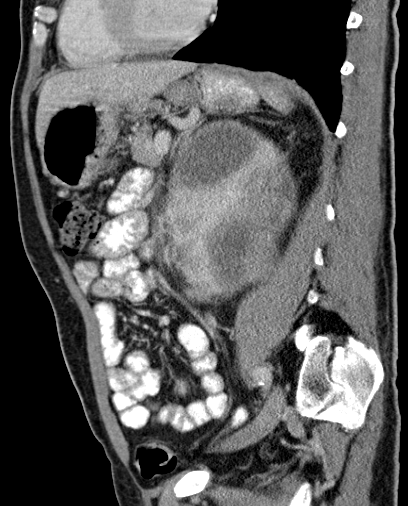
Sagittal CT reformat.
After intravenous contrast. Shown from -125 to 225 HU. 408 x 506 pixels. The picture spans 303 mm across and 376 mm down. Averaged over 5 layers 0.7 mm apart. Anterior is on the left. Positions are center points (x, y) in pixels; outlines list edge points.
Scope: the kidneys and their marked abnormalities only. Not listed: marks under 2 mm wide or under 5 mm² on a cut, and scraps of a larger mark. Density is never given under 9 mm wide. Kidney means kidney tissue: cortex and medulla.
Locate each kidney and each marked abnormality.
Left kidney tissue: outline (262, 142) (268, 143) (288, 163) (296, 178) (302, 196) (301, 205) (298, 211) (281, 228) (279, 232) (271, 267) (262, 274) (249, 288) (227, 298) (208, 298) (191, 286) (186, 285) (178, 274) (176, 267) (174, 243) (161, 224) (165, 209) (160, 198) (165, 180) (167, 178) (172, 178) (177, 183) (188, 188) (203, 188) (215, 185) (238, 172) (249, 161) (252, 160) (255, 157) (257, 150).
- The left kidney has a lesion of 7.3 x 4.3 cm, anterior part, outline (214, 123) (236, 123) (256, 133) (262, 139) (262, 144) (258, 149) (255, 158) (239, 172) (216, 185) (204, 188) (186, 188) (176, 183) (169, 175) (173, 158) (179, 150) (180, 145) (187, 139) (200, 133) (207, 126); about 30 HU inside, lower than the kidney tissue beside it (about 95 HU).
- The left kidney has a lesion of 4.9 x 4.1 cm, outline (219, 216) (241, 216) (253, 218) (253, 230) (250, 237) (250, 241) (248, 245) (239, 252) (239, 258) (247, 270) (247, 273) (241, 278) (222, 277) (218, 275) (216, 272) (214, 260) (207, 244) (207, 235) (213, 225) (215, 218); average density 35 HU, hypodense to the adjacent parenchyma (75 HU).